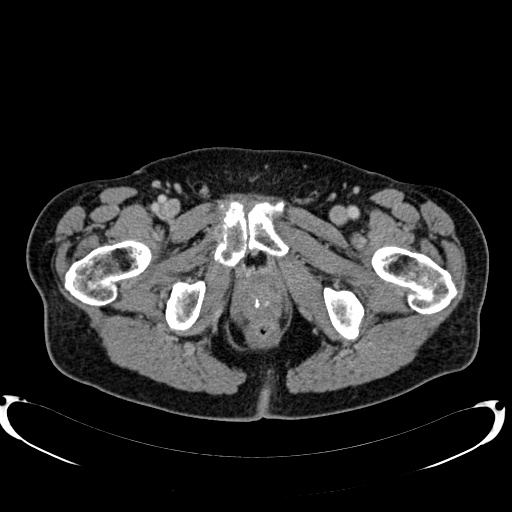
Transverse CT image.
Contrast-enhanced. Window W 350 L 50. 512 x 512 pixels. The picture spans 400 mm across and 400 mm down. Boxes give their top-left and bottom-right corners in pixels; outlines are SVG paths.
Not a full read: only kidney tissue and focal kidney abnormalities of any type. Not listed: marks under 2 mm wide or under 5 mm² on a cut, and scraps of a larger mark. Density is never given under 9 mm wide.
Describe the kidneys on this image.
No kidney is on this slice, which lies roughly 20 cm below the level of the kidneys.